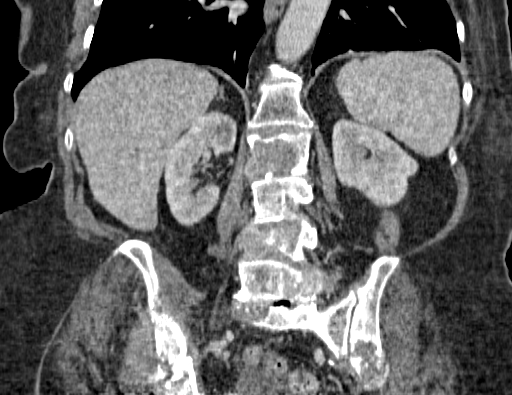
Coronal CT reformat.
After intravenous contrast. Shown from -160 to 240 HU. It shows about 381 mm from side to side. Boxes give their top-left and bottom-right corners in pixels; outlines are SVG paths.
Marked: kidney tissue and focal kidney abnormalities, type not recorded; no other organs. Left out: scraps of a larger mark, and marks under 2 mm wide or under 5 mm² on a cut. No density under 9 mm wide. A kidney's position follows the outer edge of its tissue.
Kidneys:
Right kidney x1=163 y1=111 x2=238 y2=228. The left renal parenchyma is at x1=331 y1=117 x2=420 y2=208.
No abnormality is recorded in either kidney on this cut.